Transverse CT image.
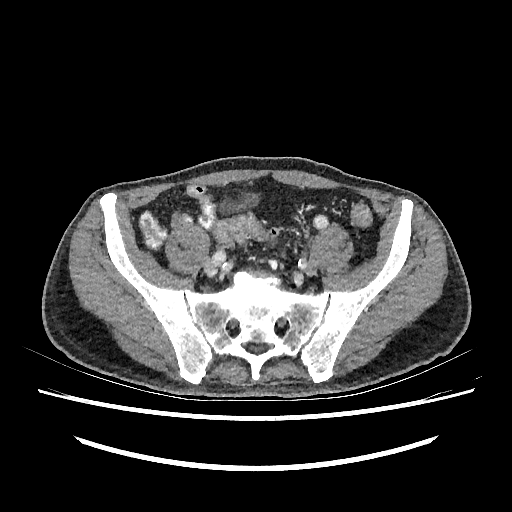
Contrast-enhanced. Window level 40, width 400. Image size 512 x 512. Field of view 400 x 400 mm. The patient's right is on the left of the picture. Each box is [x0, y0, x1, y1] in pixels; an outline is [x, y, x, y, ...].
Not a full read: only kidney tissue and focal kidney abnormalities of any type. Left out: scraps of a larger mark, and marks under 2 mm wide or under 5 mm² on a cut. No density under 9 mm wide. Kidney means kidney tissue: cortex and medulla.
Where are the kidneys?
No kidney is on this slice, which lies roughly 9 cm below the level of the kidneys.
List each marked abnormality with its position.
None.